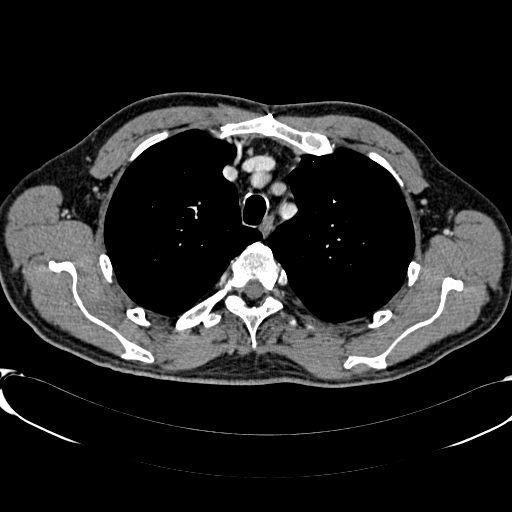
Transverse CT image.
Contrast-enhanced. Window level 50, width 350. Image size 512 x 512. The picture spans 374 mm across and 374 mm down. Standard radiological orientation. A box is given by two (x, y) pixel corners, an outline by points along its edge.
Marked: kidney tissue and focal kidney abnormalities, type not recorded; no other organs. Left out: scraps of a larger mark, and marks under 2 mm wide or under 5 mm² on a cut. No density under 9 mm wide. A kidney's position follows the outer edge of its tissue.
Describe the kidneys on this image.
This slice is about 20 cm above the level of the kidneys and shows no kidney.